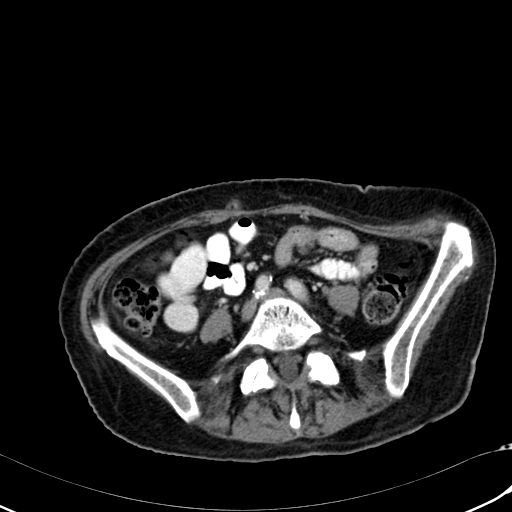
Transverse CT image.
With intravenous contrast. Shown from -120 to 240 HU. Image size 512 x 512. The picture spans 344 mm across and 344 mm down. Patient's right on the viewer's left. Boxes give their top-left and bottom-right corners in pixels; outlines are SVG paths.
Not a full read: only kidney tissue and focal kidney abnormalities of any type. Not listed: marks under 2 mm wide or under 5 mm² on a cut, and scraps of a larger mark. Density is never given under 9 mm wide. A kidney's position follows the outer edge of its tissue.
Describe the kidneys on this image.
This slice is roughly 3 cm below the level of the kidneys and shows no kidney.